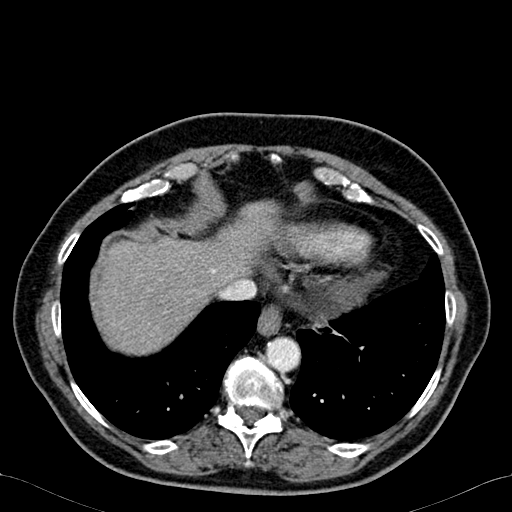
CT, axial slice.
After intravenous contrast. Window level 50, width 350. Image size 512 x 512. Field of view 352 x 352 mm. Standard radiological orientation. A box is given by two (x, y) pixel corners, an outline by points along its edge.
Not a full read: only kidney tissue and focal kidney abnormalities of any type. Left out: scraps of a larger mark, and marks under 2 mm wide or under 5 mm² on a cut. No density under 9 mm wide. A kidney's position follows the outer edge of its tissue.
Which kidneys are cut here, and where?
No kidney is on this slice, which lies about 6 cm above the level of the kidney.
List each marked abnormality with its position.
None.